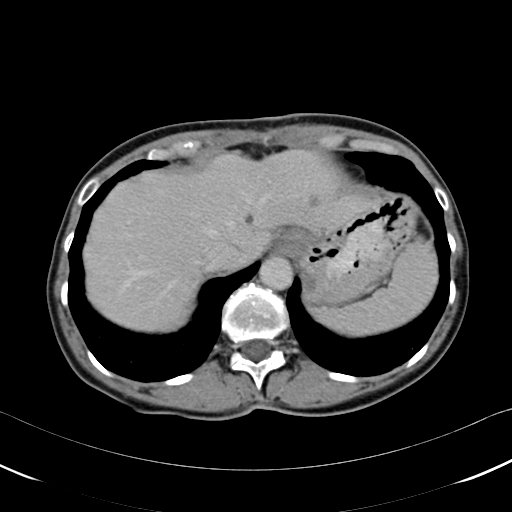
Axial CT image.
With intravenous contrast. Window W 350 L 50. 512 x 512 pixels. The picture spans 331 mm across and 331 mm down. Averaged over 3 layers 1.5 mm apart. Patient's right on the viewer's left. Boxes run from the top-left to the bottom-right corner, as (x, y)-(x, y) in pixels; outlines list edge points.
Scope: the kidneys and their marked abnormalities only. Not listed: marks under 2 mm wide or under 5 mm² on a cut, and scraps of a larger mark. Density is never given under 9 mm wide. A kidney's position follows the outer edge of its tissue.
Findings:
No kidney is on this slice, which lies roughly 3 cm above the level of the kidneys.